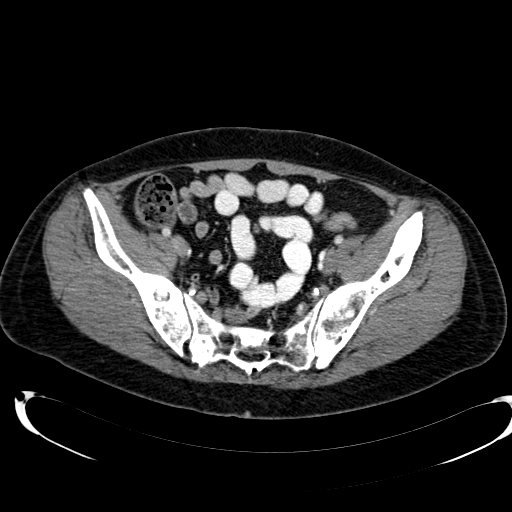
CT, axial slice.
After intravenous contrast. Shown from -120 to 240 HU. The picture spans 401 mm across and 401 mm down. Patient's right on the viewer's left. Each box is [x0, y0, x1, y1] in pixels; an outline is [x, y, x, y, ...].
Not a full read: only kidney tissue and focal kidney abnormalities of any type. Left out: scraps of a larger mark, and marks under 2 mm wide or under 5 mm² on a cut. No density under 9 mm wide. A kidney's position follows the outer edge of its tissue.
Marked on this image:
This slice is roughly 7 cm below the level of the kidneys and shows no kidney.